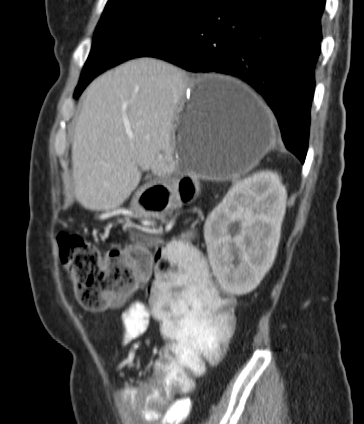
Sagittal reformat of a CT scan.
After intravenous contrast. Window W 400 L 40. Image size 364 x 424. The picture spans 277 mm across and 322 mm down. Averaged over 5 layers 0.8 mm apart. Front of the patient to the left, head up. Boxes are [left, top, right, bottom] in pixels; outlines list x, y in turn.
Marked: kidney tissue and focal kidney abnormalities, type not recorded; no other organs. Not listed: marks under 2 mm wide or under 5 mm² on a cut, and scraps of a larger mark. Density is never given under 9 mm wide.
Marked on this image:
Right kidney [202, 169, 289, 296].
No focal abnormality is marked in the right kidney on this image.